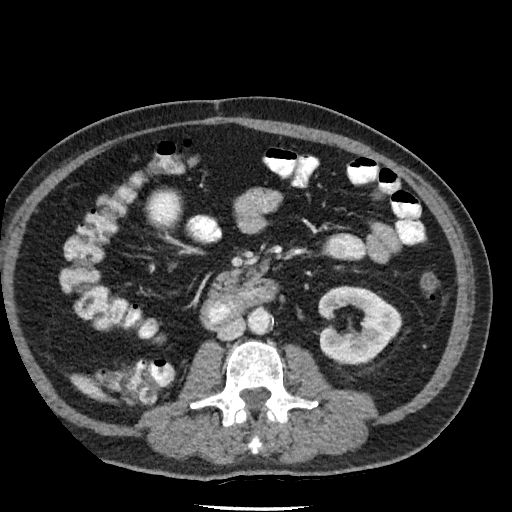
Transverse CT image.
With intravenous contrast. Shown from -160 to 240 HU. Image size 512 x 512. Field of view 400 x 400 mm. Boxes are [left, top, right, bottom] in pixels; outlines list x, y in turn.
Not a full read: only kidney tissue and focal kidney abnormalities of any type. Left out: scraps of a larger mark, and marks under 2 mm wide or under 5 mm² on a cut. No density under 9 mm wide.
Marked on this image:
The right renal fossa holds no kidney. Left kidney tissue: outline [341, 288, 362, 289, 376, 295, 390, 305, 397, 312, 400, 318, 400, 327, 397, 333, 380, 351, 364, 362, 352, 363, 339, 361, 326, 354, 321, 348, 320, 337, 321, 333, 325, 330, 331, 330, 340, 336, 345, 336, 348, 334, 359, 334, 364, 329, 365, 315, 361, 310, 354, 306, 347, 305, 344, 307, 337, 308, 335, 310, 322, 310, 320, 306, 321, 299, 322, 300, 329, 292].
No focal abnormality is marked in the left kidney on this image.